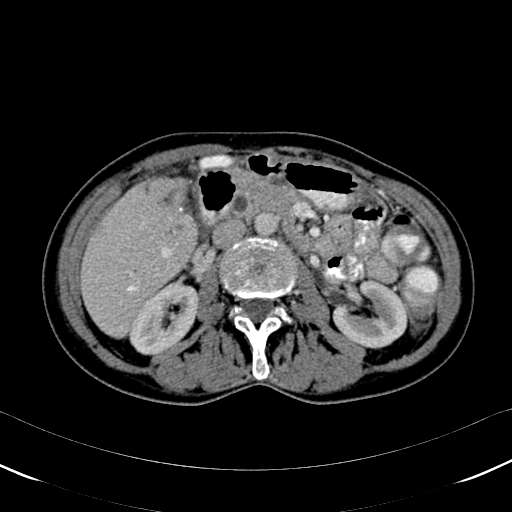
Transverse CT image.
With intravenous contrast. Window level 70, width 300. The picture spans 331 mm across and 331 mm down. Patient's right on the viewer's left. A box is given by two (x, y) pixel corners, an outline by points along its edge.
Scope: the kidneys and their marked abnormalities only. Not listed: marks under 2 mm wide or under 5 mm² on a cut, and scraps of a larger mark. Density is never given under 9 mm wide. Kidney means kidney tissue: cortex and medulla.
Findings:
Right kidney tissue: outline (176, 282) (181, 282) (187, 286) (192, 286) (195, 289) (196, 298) (198, 299) (198, 311) (196, 312) (195, 320) (193, 321) (192, 326) (190, 327) (186, 336) (184, 336) (183, 339) (180, 340) (176, 345) (171, 346) (170, 348) (160, 351) (156, 354) (139, 353) (135, 347) (131, 345) (130, 340) (131, 325) (133, 324) (133, 320) (138, 315) (139, 309) (152, 295) (160, 291) (161, 289) (165, 288) (166, 286). Left kidney tissue: outline (364, 281) (374, 281) (390, 289) (399, 298) (406, 311) (407, 325) (404, 333) (396, 340) (384, 347) (365, 348) (359, 344) (354, 343) (341, 333) (333, 321) (333, 311) (338, 304) (344, 304) (358, 317) (360, 318) (364, 316) (369, 318) (374, 315) (375, 309) (373, 304) (362, 297) (358, 291) (358, 285).
No focal abnormality is recorded in either kidney on this cut.